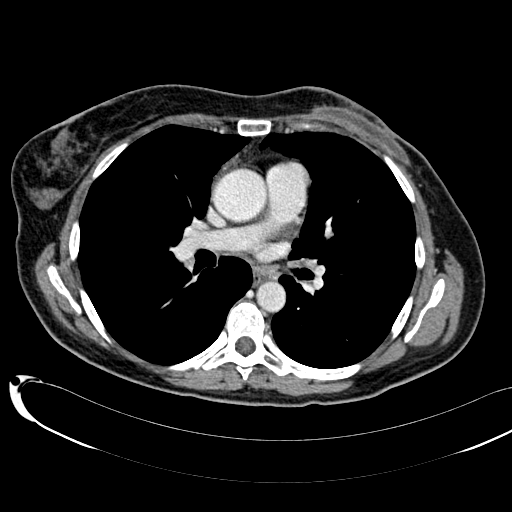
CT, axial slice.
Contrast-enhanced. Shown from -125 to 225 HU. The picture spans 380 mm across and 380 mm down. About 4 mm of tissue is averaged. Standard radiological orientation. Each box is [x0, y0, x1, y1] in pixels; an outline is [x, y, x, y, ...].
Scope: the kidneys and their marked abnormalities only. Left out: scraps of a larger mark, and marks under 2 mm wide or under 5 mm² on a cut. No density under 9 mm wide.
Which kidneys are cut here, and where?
No kidney is on this slice, which lies roughly 13 cm above the level of the kidneys.
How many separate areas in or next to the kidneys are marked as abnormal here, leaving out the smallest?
None.